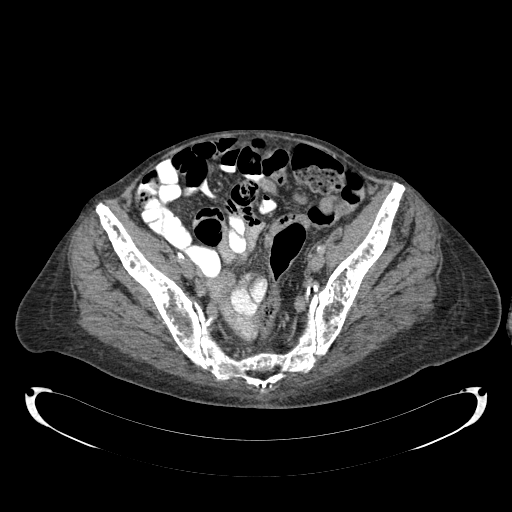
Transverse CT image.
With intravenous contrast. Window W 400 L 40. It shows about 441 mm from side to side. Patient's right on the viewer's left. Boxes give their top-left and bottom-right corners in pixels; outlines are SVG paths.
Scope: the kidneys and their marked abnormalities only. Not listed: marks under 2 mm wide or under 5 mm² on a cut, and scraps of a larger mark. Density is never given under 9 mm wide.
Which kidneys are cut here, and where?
No kidney is on this slice, which lies roughly 5 cm below the level of the kidneys.
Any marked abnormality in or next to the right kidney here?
No.
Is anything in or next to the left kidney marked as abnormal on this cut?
No.